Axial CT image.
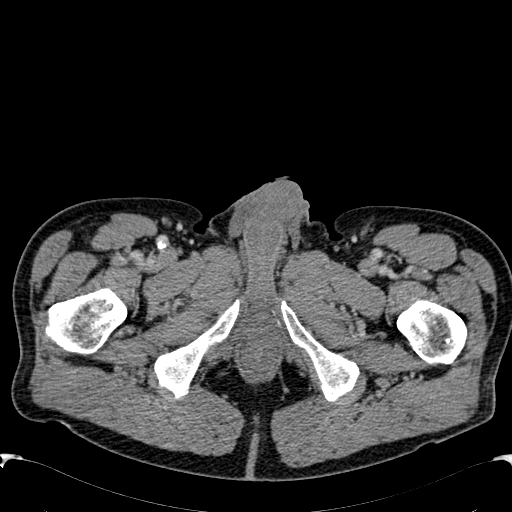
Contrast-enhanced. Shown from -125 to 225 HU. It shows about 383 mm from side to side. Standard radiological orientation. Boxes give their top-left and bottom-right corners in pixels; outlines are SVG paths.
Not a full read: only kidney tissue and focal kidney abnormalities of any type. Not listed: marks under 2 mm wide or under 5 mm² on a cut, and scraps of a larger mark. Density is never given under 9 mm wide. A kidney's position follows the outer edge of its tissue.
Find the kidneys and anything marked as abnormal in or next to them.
No kidney is on this slice, which lies about 22 cm below the level of the kidneys.